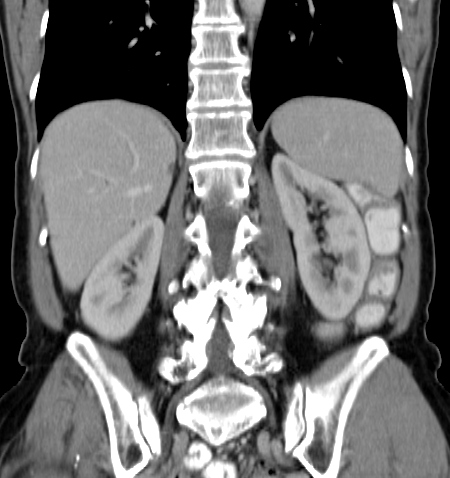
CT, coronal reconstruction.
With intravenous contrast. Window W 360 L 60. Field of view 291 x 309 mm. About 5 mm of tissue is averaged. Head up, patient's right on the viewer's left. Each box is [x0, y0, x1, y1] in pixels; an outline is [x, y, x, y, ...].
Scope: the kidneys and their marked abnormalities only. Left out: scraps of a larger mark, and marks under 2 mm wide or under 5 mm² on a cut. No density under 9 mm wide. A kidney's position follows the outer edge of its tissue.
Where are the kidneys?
Right kidney tissue: [78, 214, 167, 342]. Left kidney [270, 151, 372, 324].
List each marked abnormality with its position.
No focal abnormality is marked in either kidney on this image.